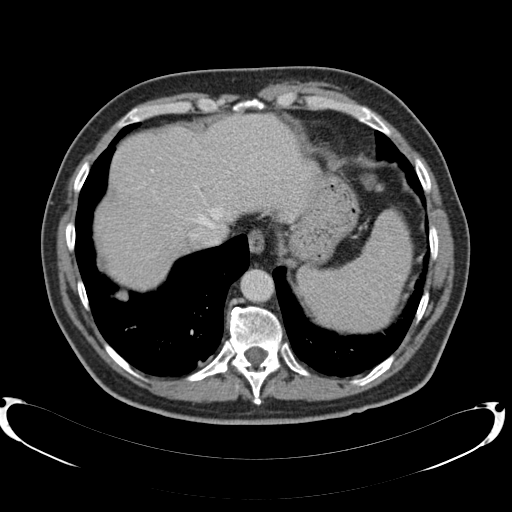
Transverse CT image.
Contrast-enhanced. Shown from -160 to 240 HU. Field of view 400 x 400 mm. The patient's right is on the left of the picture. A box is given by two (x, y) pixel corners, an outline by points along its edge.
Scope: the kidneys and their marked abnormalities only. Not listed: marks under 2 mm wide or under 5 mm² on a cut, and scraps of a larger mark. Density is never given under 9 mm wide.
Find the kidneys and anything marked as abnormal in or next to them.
This slice is about 3 cm above the level of the kidneys and shows no kidney.